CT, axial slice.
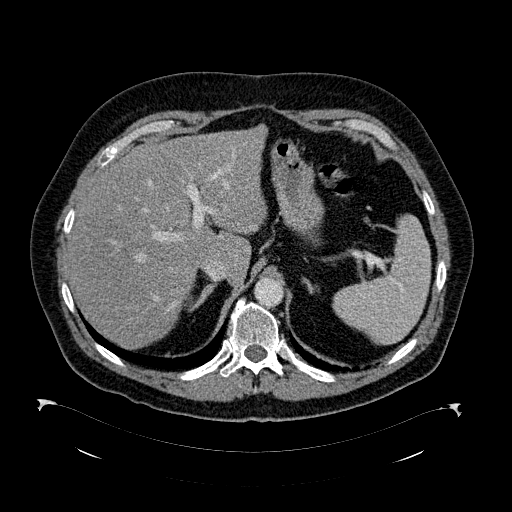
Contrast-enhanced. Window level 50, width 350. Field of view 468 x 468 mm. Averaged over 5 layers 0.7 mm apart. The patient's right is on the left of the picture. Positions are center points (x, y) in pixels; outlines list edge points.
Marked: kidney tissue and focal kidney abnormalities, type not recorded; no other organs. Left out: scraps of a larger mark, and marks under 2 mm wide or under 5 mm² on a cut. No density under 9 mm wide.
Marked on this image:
The slice lies above the level of the kidneys, by less than 3 cm; no kidney tissue is cut.